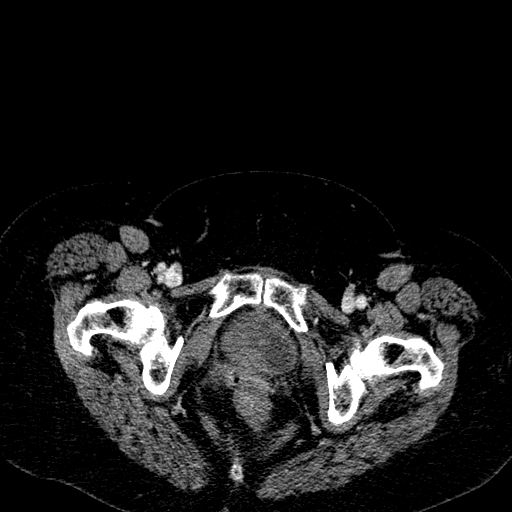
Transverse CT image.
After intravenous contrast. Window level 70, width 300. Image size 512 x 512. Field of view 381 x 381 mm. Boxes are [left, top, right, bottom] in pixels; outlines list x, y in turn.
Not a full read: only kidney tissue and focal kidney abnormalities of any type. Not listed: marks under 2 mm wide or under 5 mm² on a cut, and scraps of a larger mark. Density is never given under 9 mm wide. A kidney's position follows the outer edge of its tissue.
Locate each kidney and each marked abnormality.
No kidney is on this slice, which lies about 17 cm below the level of the kidneys.